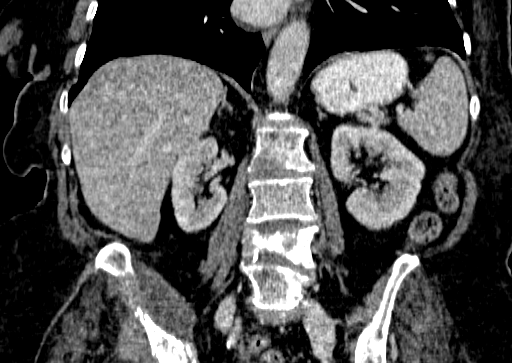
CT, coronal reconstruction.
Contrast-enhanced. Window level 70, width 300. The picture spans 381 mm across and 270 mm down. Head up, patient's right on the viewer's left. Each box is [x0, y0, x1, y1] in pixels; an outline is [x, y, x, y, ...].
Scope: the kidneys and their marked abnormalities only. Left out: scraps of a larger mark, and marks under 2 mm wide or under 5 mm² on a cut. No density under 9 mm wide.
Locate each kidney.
The right renal parenchyma is at [169, 135, 229, 234]. The left renal parenchyma is at [328, 123, 427, 232].
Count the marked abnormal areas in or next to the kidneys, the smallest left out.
None to list on this cut.
The left kidney shows no marked abnormality here.